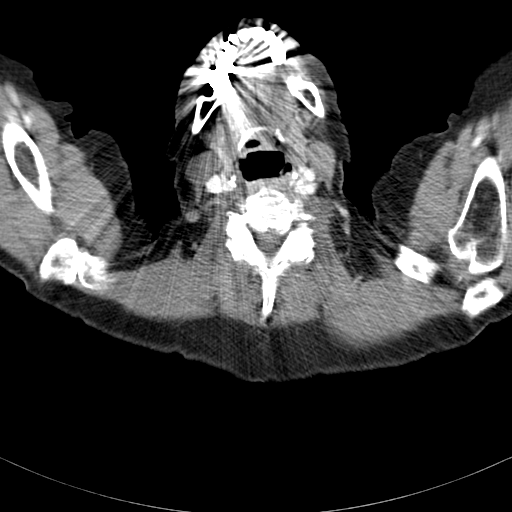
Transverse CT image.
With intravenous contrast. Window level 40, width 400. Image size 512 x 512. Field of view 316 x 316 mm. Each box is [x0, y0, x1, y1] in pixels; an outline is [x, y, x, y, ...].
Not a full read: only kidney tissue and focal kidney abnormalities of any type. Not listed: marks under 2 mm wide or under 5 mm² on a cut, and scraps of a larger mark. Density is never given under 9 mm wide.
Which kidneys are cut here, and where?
The slice lies above the level of the kidneys, by roughly 21 cm; no kidney tissue is cut.
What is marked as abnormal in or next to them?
None.